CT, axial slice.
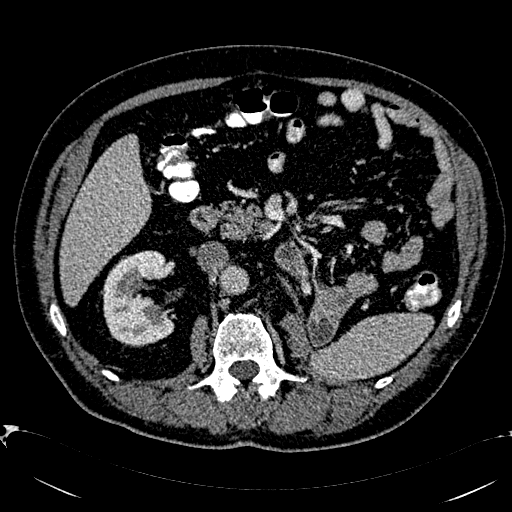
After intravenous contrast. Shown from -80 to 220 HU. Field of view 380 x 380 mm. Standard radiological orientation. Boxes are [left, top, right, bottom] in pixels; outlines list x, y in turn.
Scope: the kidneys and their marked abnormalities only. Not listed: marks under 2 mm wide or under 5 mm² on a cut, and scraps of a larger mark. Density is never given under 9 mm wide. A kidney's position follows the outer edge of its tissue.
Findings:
Right kidney tissue: outline [146, 251, 159, 252, 161, 255, 164, 256, 164, 264, 158, 274, 152, 276, 151, 278, 144, 278, 141, 280, 139, 287, 137, 288, 135, 294, 133, 295, 133, 297, 136, 298, 137, 296, 140, 296, 148, 303, 154, 303, 162, 308, 170, 315, 171, 321, 174, 323, 174, 330, 168, 337, 164, 338, 163, 340, 157, 341, 154, 344, 144, 346, 131, 346, 116, 340, 110, 333, 105, 318, 104, 286, 105, 280, 108, 277, 109, 272, 121, 260, 123, 260, 125, 257, 135, 255, 136, 253]; the slice crosses its mid portion. There is no left kidney.
The right kidney shows no marked focal abnormality here.